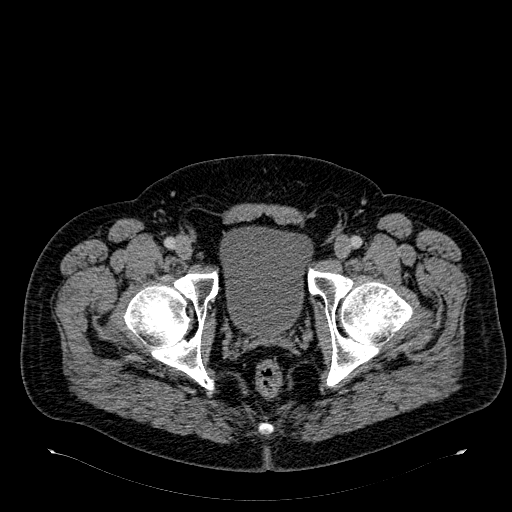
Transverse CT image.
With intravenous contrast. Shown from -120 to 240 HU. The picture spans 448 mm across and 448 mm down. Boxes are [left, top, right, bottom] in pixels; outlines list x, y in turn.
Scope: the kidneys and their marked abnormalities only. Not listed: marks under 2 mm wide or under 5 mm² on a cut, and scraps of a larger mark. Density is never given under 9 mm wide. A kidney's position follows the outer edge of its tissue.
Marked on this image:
No kidney is on this slice, which lies roughly 21 cm below the level of the kidneys.